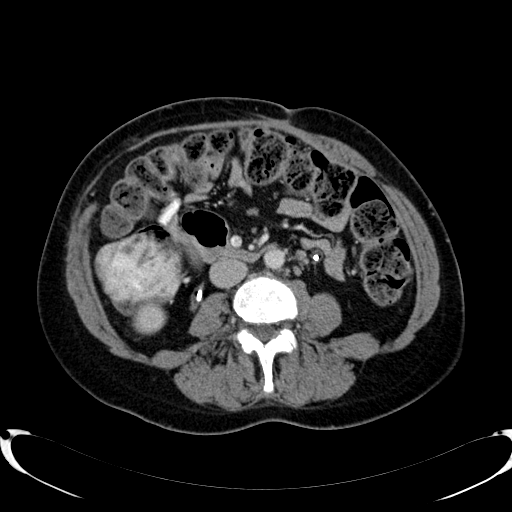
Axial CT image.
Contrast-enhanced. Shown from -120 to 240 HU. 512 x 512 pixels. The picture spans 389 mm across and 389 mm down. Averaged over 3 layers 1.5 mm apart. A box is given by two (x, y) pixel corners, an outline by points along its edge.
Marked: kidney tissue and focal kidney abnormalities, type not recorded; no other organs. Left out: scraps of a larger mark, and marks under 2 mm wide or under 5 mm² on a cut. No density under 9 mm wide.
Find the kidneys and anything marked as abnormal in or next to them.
Right kidney tissue: (133, 302)-(168, 336); the slice crosses its lower pole. No left kidney on this image.
The right kidney shows no marked focal lesion here.